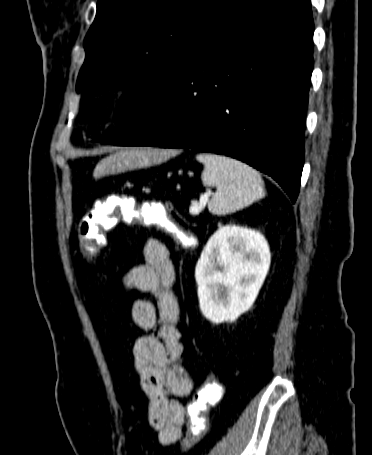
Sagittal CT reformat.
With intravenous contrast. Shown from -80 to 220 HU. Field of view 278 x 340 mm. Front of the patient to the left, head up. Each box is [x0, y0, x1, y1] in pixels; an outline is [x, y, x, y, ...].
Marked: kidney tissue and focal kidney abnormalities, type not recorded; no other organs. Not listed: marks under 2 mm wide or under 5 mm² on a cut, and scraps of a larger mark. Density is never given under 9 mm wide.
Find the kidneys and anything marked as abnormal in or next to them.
Left kidney tissue: [193, 223, 273, 327].
No focal lesion is recorded in the left kidney on this cut.